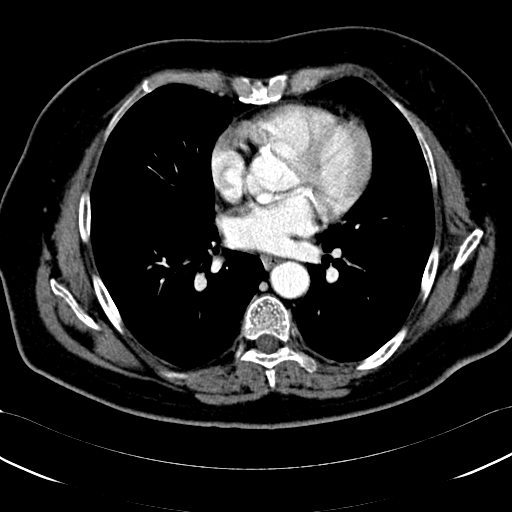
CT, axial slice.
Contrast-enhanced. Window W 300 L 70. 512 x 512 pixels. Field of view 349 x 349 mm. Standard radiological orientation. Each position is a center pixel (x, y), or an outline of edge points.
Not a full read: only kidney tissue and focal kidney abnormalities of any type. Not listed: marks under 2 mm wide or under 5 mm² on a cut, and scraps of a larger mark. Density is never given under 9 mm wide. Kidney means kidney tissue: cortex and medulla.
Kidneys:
This slice is about 9 cm above the level of the kidneys and shows no kidney.